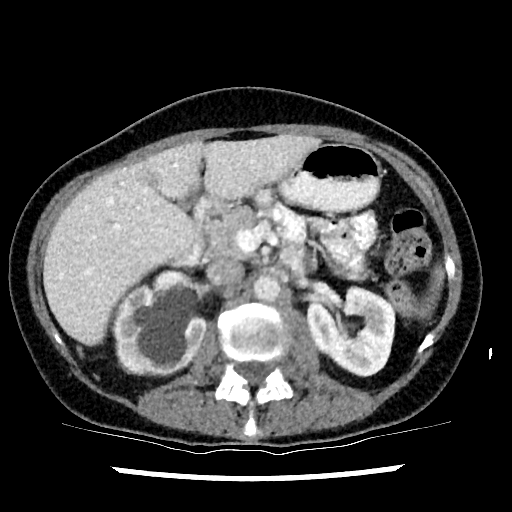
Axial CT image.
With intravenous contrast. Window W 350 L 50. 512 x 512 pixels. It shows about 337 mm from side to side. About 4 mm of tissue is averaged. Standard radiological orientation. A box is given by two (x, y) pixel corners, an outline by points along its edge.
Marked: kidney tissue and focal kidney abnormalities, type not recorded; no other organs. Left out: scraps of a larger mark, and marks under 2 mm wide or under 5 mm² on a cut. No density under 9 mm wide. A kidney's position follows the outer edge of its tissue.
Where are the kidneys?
Right kidney tissue: outline (144, 286) (149, 287) (155, 301) (153, 302) (152, 307) (142, 307) (135, 312) (135, 315) (137, 316) (137, 323) (143, 325) (143, 331) (141, 332) (140, 337) (138, 338) (137, 345) (154, 366) (166, 365) (167, 363) (173, 363) (174, 365) (175, 363) (180, 362) (182, 357) (184, 356) (185, 349) (187, 348) (187, 343) (185, 342) (185, 331) (190, 326) (191, 322) (195, 321) (196, 319) (202, 319) (203, 321) (205, 321) (205, 324) (207, 325) (204, 342) (202, 343) (201, 348) (196, 353) (194, 359) (185, 368) (180, 369) (178, 372) (174, 372) (170, 375) (134, 374) (133, 372) (128, 372) (123, 368) (122, 364) (120, 363) (119, 357) (117, 356) (117, 341) (115, 340) (114, 336) (114, 321) (117, 317) (117, 311) (119, 310) (119, 307) (122, 304) (122, 302) (134, 290) (136, 290) (138, 287), at the level of its mid portion. Left kidney tissue: outline (351, 287) (359, 287) (360, 289) (368, 290) (369, 292) (381, 296) (392, 305) (393, 310) (395, 311) (395, 336) (393, 337) (392, 349) (390, 350) (389, 360) (387, 361) (386, 366) (380, 372) (374, 375) (370, 375) (369, 377) (362, 377) (361, 375) (352, 374) (347, 369) (337, 365) (327, 354) (325, 354) (319, 348) (318, 344) (316, 343) (316, 340) (313, 337) (313, 332) (310, 328) (310, 323) (308, 322) (308, 310) (310, 309) (311, 304) (322, 305) (333, 316) (334, 321) (336, 322) (337, 327) (339, 328) (340, 336) (341, 334) (347, 339) (356, 339) (359, 336) (360, 331) (366, 326) (366, 322) (365, 319) (362, 316) (359, 316) (358, 314) (346, 313) (346, 293); the slice crosses its mid portion.
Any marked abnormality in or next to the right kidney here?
No. No focal abnormality is recorded in the right kidney on this cut.
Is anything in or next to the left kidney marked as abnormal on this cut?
No. The left kidney shows no marked focal abnormality here.